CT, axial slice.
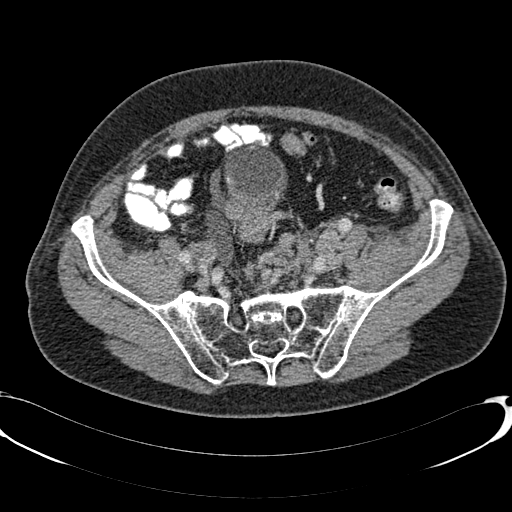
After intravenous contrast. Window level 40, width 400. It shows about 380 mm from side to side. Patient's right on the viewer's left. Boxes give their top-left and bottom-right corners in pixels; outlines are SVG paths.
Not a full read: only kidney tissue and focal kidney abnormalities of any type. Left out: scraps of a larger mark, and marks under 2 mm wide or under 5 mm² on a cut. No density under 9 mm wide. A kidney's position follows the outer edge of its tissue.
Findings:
No kidney is on this slice, which lies roughly 9 cm below the level of the kidneys.